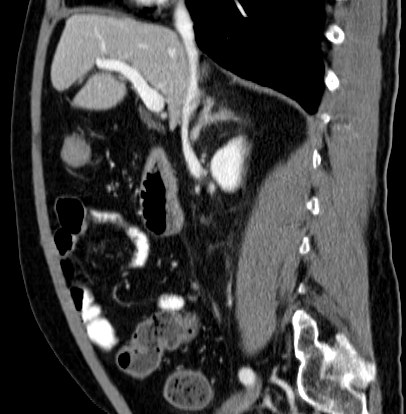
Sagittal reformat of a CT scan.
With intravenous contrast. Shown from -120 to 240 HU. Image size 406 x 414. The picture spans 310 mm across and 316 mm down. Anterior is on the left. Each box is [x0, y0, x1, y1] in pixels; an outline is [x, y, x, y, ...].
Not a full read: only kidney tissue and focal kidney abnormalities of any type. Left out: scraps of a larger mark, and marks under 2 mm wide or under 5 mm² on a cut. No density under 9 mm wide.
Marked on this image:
The right renal parenchyma is at [209, 137, 248, 193].